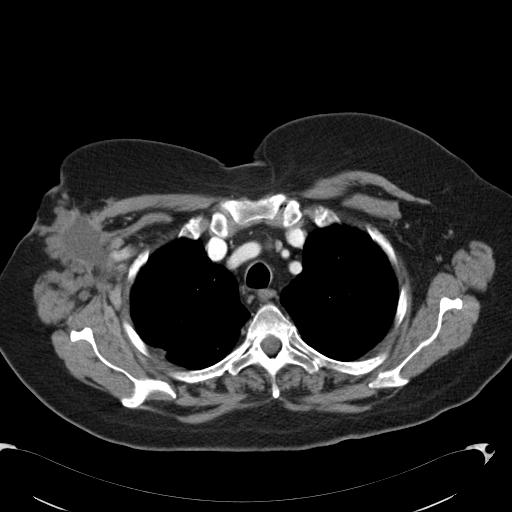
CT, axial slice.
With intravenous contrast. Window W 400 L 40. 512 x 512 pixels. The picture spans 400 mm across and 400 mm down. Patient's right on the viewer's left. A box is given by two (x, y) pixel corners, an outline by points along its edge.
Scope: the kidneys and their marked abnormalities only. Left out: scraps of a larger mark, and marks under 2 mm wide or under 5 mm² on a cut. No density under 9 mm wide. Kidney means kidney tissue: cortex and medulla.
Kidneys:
No kidney is on this slice, which lies roughly 21 cm above the level of the kidneys.